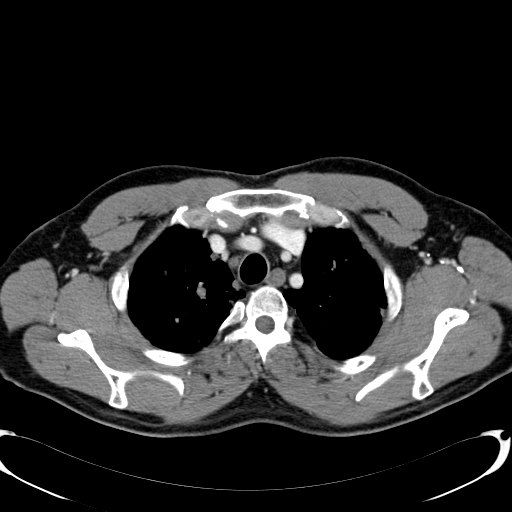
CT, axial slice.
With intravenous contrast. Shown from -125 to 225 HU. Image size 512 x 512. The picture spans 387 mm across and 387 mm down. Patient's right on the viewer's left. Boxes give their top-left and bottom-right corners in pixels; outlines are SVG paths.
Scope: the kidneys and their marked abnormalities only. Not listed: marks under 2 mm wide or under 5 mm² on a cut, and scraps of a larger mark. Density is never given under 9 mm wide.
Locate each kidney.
This slice is about 21 cm above the level of the kidney and shows no kidney.
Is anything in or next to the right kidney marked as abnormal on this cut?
No.
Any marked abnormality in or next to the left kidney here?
No.